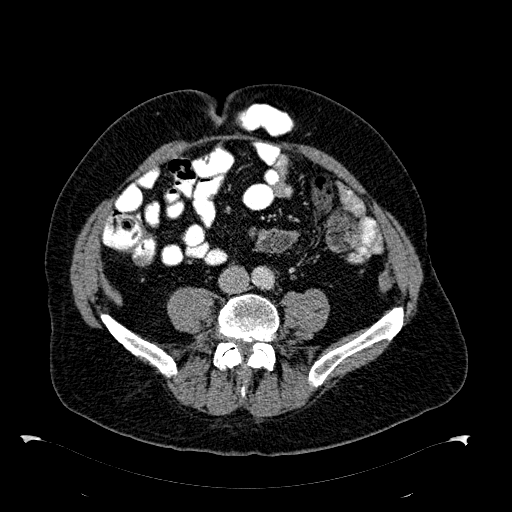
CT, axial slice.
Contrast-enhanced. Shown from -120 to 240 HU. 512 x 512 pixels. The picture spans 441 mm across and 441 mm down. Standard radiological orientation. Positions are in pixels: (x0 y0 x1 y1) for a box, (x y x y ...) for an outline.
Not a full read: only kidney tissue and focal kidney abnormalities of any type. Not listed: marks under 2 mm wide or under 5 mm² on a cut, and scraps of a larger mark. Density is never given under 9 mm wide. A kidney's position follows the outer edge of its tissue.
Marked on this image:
This slice is roughly 5 cm below the level of the kidneys and shows no kidney.